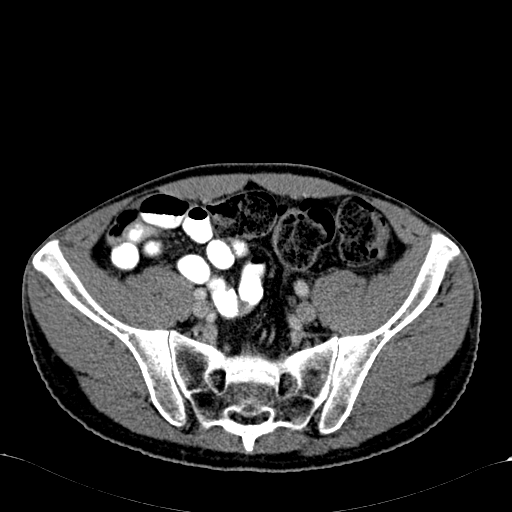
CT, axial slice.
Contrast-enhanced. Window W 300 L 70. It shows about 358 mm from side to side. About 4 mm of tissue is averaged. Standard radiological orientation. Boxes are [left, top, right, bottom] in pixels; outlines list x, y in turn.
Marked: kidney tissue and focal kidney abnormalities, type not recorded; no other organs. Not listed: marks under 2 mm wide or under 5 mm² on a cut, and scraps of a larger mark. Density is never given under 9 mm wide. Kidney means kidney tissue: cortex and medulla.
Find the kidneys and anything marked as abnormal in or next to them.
No kidney is on this slice, which lies roughly 8 cm below the level of the kidney.